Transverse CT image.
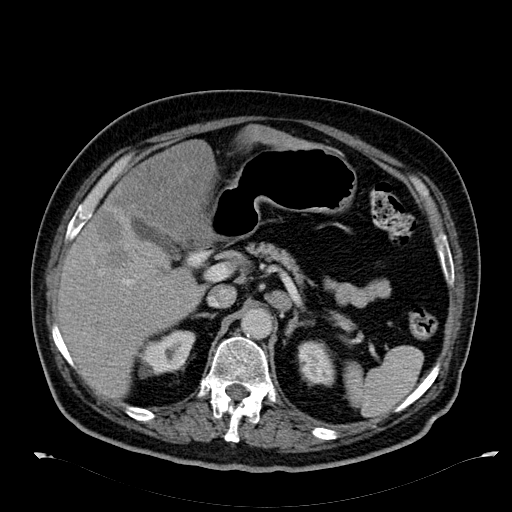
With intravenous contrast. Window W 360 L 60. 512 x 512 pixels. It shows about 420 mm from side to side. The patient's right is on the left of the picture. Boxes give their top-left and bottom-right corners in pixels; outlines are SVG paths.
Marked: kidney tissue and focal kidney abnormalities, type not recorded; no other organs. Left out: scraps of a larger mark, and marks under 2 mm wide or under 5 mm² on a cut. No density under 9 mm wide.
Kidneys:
Right kidney tissue: outline M176 332H188L194 335V343L191 347L187 361L182 367L178 369L165 371L153 375L154 372L152 368L147 364L141 363V358L145 350L148 348L149 345L159 343L168 335Z, at the level of its upper third. Left kidney tissue: x1=297 y1=341 x2=336 y2=387, cut through its upper third.
[{"finding": "lesion", "kidney": "right", "site": "posterolateral part", "size": "14 x 12 mm", "density": "about 10 HU inside, near water density", "location": "x1=136 y1=363 x2=155 y2=380"},
{"finding": "lesion", "kidney": "right", "size": "9 x 6 mm", "location": "x1=164 y1=348 x2=174 y2=361"},
{"finding": "lesion", "kidney": "left", "site": "medial part", "size": "6 x 4 mm", "location": "x1=298 y1=360 x2=307 y2=369"}]